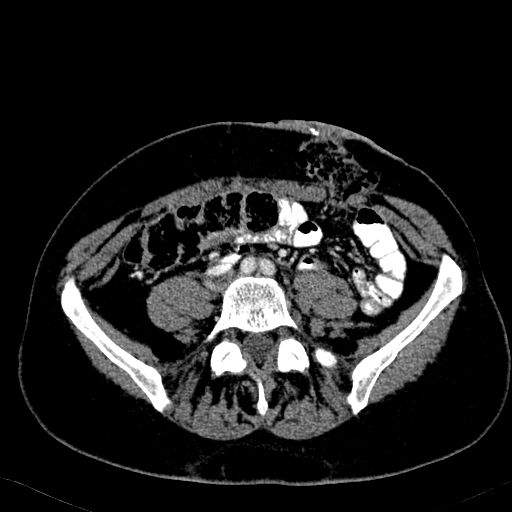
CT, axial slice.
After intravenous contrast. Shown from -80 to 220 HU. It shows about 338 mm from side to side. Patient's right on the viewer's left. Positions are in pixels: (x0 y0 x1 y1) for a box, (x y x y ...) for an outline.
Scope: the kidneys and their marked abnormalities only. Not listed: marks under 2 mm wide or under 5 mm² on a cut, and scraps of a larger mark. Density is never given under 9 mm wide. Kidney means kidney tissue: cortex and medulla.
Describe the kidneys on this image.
This slice is about 3 cm below the level of the kidneys and shows no kidney.